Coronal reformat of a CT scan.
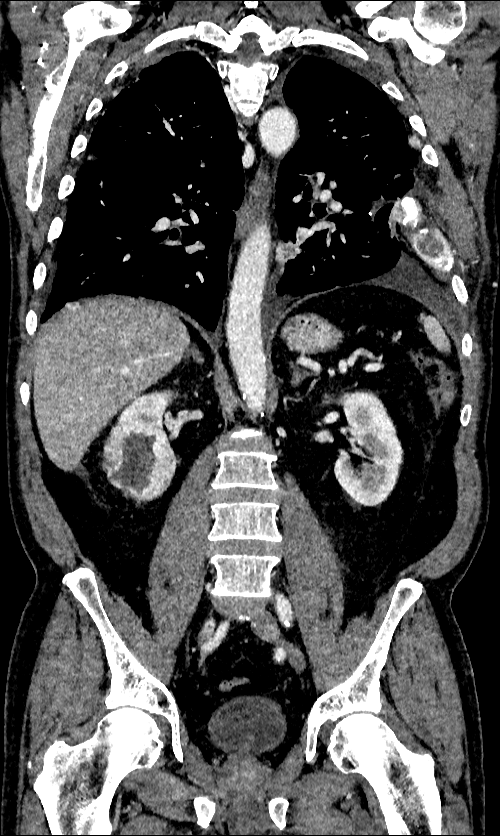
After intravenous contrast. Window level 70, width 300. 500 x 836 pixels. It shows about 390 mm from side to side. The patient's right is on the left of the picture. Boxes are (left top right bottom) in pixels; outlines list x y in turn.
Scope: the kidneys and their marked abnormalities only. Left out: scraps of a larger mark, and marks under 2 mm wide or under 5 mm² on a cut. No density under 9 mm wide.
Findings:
The right renal parenchyma is at (103 388 181 503). Left kidney tissue: (332 389 405 509).
48 by 37 mm abnormality of the right kidney, outline (132 431 135 434 143 432 146 435 154 435 155 438 152 448 156 459 154 466 149 470 147 477 150 480 149 485 140 493 135 490 128 490 122 488 120 483 114 482 111 479 112 471 119 468 122 463 122 443 131 434); attenuation near 25 HU, lower than the kidney tissue beside it (about 140 HU).
No focal abnormality is marked in the left kidney on this image.